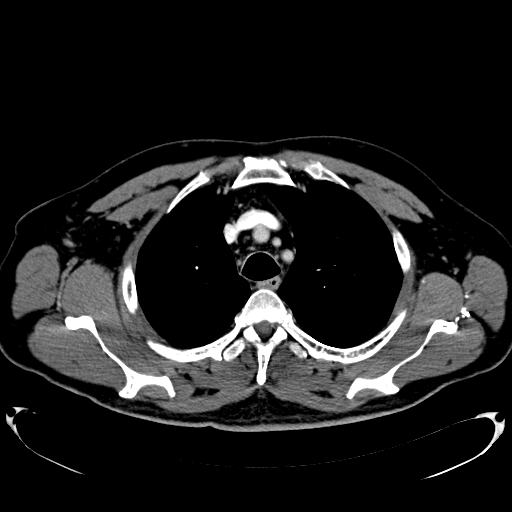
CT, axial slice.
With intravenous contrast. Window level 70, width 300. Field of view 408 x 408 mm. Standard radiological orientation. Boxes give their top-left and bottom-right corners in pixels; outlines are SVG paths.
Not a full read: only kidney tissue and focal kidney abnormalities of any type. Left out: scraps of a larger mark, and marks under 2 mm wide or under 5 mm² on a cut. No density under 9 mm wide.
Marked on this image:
This slice is roughly 25 cm above the level of the kidneys and shows no kidney.